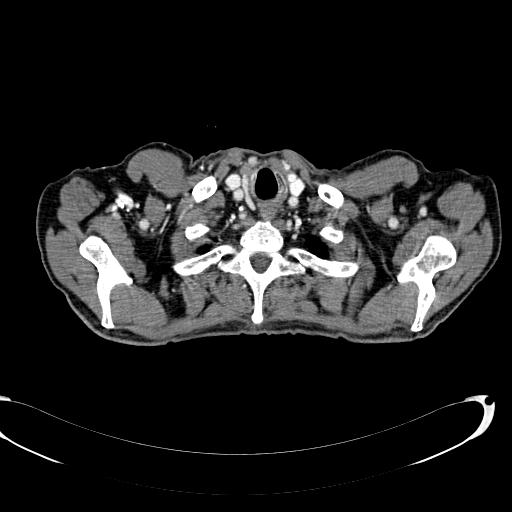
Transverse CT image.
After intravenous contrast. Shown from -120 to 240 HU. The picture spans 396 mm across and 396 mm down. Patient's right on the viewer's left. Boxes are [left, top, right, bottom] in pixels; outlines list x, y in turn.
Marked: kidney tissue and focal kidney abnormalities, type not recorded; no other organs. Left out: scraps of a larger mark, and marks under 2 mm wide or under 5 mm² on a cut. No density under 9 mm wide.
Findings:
The slice lies above the level of the kidney, by roughly 26 cm; no kidney tissue is cut.